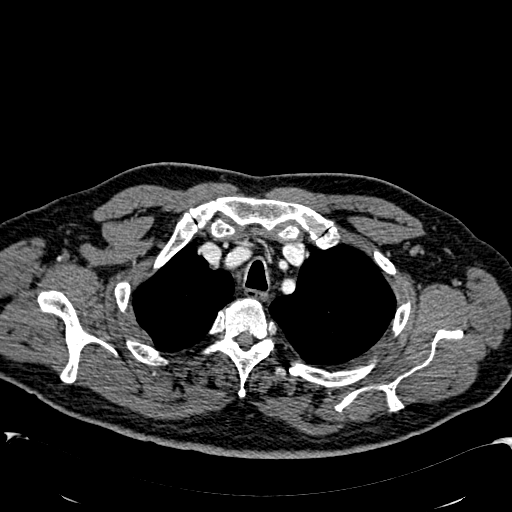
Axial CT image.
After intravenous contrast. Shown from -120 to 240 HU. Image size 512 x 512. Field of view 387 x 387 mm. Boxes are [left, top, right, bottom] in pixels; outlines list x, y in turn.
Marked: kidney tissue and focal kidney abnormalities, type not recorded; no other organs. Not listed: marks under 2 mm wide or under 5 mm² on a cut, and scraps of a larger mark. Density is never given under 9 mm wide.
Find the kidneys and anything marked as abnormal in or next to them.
This slice is about 22 cm above the level of the kidneys and shows no kidney.